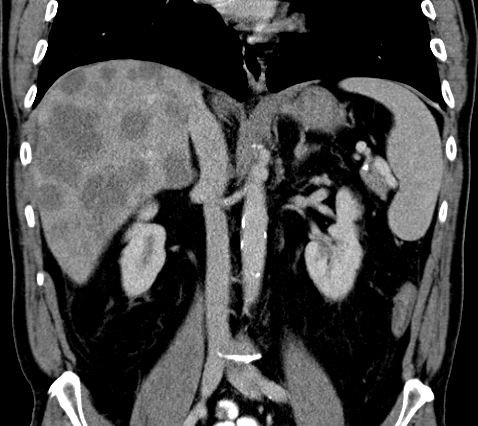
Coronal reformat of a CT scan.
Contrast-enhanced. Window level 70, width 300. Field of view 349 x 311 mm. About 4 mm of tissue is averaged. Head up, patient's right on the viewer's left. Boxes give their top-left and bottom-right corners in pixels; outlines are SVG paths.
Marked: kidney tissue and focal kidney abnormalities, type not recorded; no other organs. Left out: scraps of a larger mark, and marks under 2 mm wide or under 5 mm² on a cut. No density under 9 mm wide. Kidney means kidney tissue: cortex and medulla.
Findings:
The right renal parenchyma is at x1=118 y1=200 x2=168 y2=300. Left kidney x1=303 y1=187 x2=365 y2=301.
No focal abnormality is marked in the right kidney on this image.